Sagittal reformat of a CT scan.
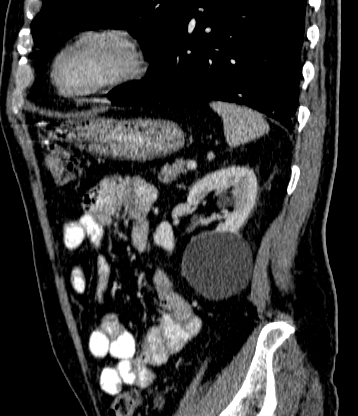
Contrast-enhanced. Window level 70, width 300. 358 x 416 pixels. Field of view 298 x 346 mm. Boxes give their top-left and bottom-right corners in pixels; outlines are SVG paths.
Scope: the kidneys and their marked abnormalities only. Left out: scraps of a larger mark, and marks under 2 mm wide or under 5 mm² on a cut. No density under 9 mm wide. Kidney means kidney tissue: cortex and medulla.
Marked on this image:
Left kidney tissue: in two parts, outline M164 223L169 224L172 228L173 241L168 249H163L161 247H159L153 239L157 228Z and outline M232 166H242L244 168L254 170L258 186L255 204L249 216L240 228L238 235H234L232 233H213L212 230L215 229L225 219L235 206L236 199L233 194L235 187L225 186L216 189L209 193L202 202H189L187 197L193 186L204 175L213 173L221 169L230 168Z.
Focal lesion of the left kidney, 62 x 58 mm, outline M207 231H212L214 233L240 234L249 243L253 256L252 278L248 285L242 292H239L232 297L222 299L220 301H209L205 299L187 283L186 279L181 274L185 247L188 246L192 238H194L198 234H204Z; average density 5 HU, near water density.